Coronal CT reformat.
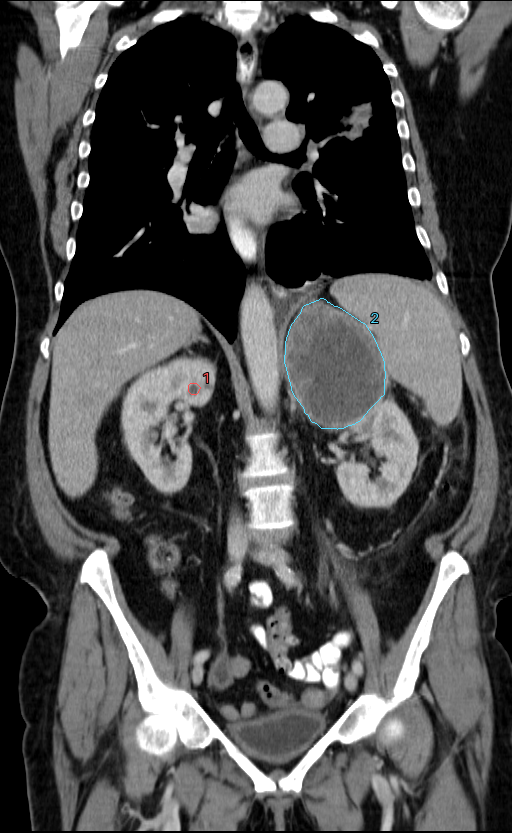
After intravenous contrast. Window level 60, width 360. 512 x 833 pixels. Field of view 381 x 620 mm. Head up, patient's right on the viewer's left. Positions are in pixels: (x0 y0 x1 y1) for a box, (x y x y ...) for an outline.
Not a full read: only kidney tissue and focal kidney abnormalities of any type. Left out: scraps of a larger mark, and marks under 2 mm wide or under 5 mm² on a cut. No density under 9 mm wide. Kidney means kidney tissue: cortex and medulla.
The right renal parenchyma is at (119 356 217 496). Left kidney tissue: outline (384 402 395 404 409 420 419 444 417 467 414 471 410 484 406 491 390 508 361 508 352 504 344 495 337 480 336 468 340 464 359 463 363 465 370 479 377 480 380 477 382 474 381 470 383 464 386 461 386 459 384 456 376 454 372 442 356 432 354 430 354 425 356 421 365 417 376 404).
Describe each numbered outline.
1. 7 x 7 mm focal abnormality of the right kidney, medial part.
2. 96 x 71 mm mass next to the left kidney, more likely adrenal than renal; about 30 HU inside, hypodense to the adjacent parenchyma (100 HU).
Marked but not outlined on the picture:
Focal abnormality of the right kidney, medial part, at (203 384 214 390).